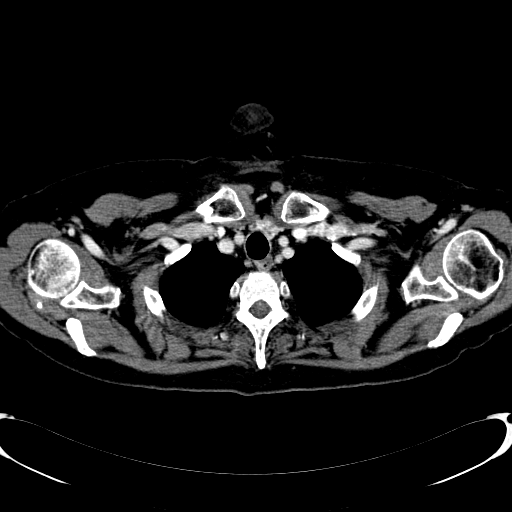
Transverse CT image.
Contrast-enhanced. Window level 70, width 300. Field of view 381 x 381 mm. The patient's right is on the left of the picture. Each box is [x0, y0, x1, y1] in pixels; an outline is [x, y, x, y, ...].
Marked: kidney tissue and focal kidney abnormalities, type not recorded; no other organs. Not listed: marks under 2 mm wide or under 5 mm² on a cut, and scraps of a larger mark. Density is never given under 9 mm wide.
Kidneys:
The slice lies above the level of the kidney, by roughly 25 cm; no kidney tissue is cut.